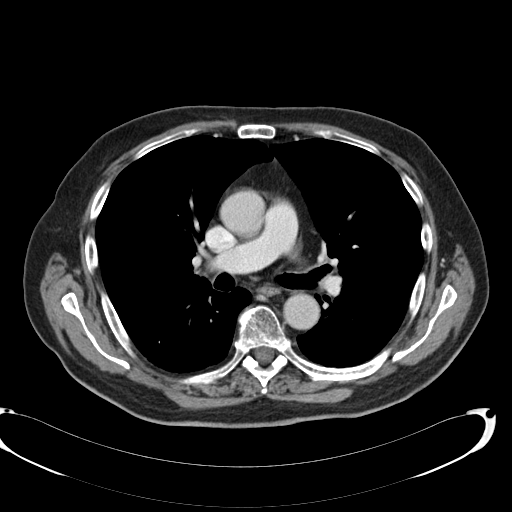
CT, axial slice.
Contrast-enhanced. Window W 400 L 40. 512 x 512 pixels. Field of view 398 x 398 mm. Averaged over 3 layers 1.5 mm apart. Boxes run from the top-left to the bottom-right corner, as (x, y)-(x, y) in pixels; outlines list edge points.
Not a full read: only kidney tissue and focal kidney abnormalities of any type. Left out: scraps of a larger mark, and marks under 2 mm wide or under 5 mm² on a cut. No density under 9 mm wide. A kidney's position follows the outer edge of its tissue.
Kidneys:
This slice is roughly 15 cm above the level of the kidneys and shows no kidney.